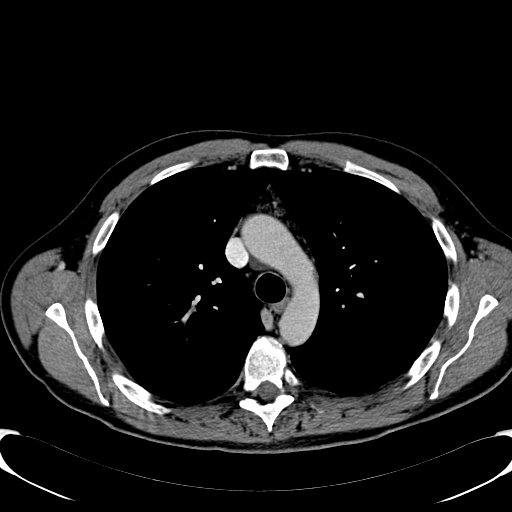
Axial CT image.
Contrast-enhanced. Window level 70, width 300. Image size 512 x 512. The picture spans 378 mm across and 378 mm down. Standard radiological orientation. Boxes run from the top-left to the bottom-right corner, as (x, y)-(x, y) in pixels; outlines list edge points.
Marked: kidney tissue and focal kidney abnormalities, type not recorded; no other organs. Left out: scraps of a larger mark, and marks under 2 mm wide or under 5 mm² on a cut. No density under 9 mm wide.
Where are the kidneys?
The slice lies above the level of the kidney, by about 20 cm; no kidney tissue is cut.
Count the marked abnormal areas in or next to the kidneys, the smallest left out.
None.